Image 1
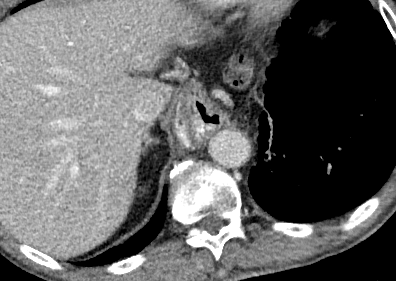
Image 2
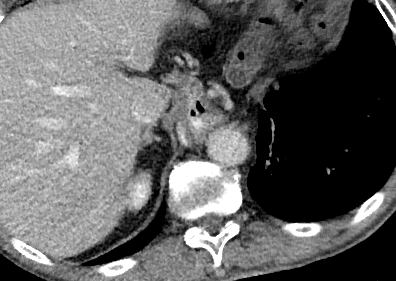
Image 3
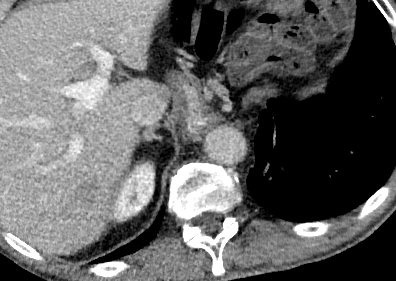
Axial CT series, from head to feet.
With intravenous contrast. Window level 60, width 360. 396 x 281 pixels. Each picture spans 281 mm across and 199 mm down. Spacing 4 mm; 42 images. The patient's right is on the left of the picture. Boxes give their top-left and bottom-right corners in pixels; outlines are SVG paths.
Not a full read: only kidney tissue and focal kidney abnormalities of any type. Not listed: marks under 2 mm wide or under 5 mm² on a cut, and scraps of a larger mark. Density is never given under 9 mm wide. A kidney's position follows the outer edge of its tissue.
The right kidney comes into view on image 2. No lesion is marked on images 1 to 3.
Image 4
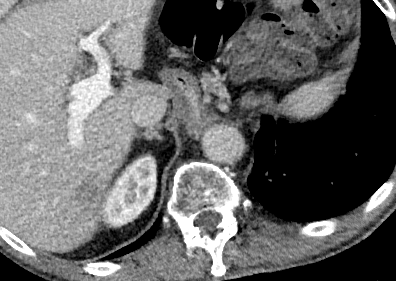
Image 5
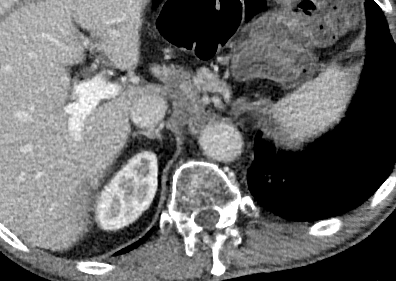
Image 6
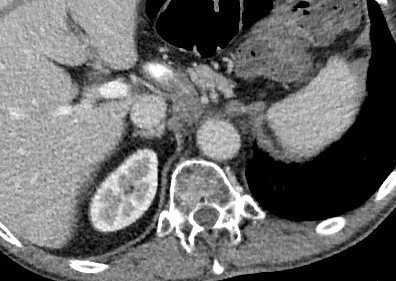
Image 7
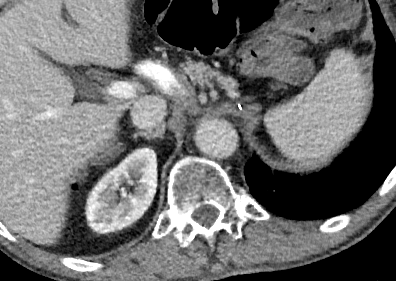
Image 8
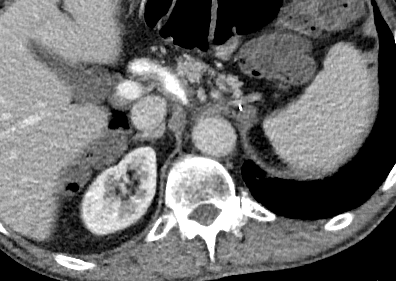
On image 8, right kidney x1=80 y1=145 x2=159 y2=238. No lesion is marked on images 4 to 8.
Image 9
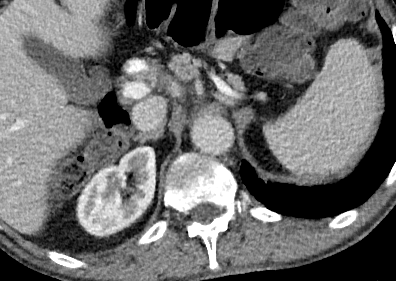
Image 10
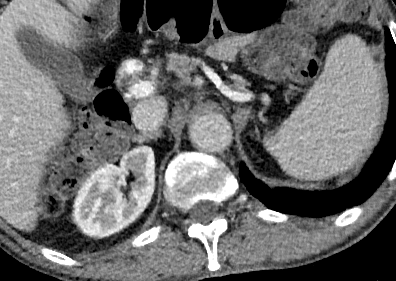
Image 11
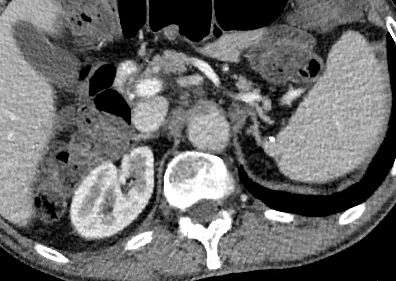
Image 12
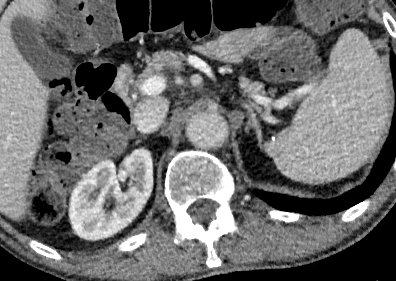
Image 11: right kidney x1=69 y1=144 x2=156 y2=241. No lesion is marked on images 9 to 12.
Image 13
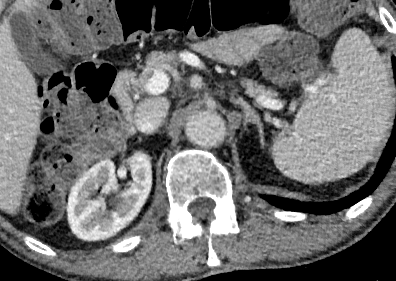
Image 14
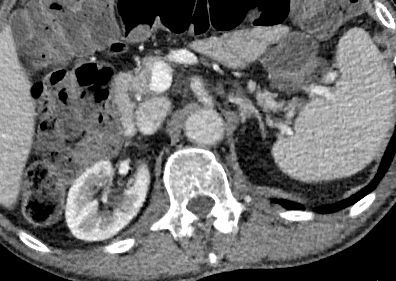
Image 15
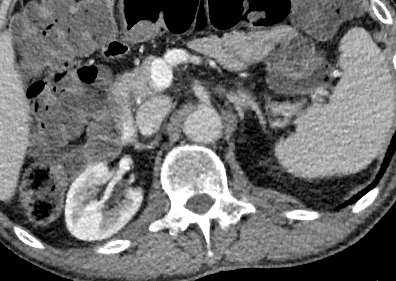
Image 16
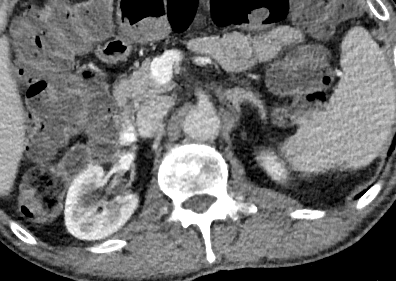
The left kidney comes into view on image 16. On image 16, right kidney outline M89 166H100L103 168L105 184L95 187V185L92 182L86 187V189L84 190L85 193L79 197V204L82 207L86 209L96 207V212L94 213L100 214L107 206L114 202L117 197H123L129 192L139 195V206L137 207L136 211L131 214L130 218L127 220V222L124 224L122 228L116 230L115 232L98 241H87L79 239L72 235L66 228L64 219V208L67 200V193L75 178Z and left kidney x1=255 y1=148 x2=289 y2=184. A lesion on the right continues beyond image 16.
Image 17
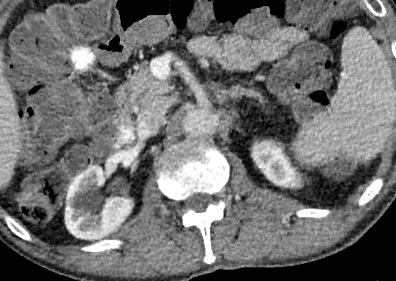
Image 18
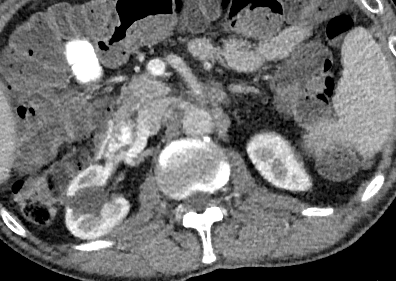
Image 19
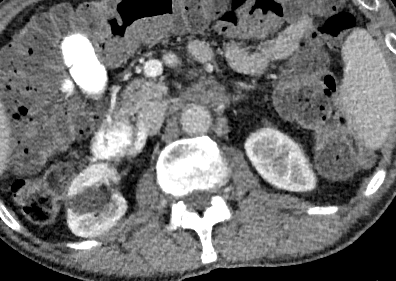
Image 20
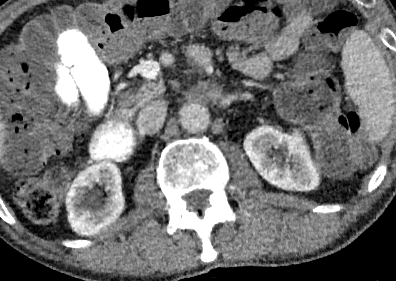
Image 18: right kidney outline M92 165H104L101 167L109 172V179L105 184L101 186L93 185L81 188L75 193L74 196L70 198L69 207L73 210V215L76 218H77L80 215H90L86 219V222L89 225L94 221H98L102 218L101 212L104 205L114 196L125 198L129 203V209L124 219L108 234L95 239H80L76 237L66 226V196L75 178L82 171L91 167Z and left kidney x1=245 y1=131 x2=313 y2=193. The right kidney shows a lesion that goes on past image 20.
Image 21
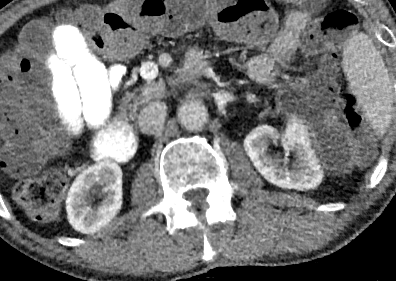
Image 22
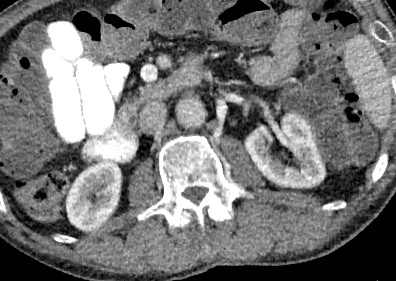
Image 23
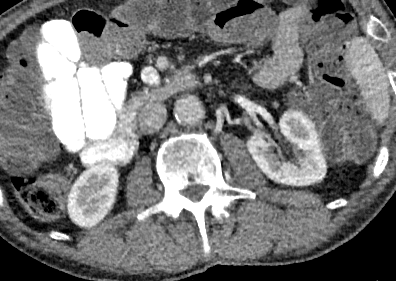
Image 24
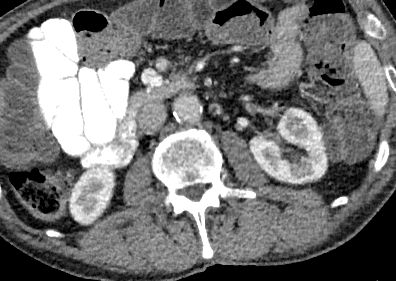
Image 23: right kidney x1=66 y1=162 x2=121 y2=230 and left kidney x1=245 y1=109 x2=328 y2=188. The right kidney has a lesion of 32 x 27 mm, at the junction of the lower third and middle third, seen from image 15 to 22; on image 18 it is at outline M105 184L106 186L104 190L108 192V197L109 199L111 197V196V200L104 206L102 210L101 213L102 219L99 221L92 222L91 223L92 224L89 225L86 223V218L90 216L89 215H81L78 218H75L73 216V211L69 208L70 197L73 196L75 192L80 188L92 185L102 186Z; about 25 HU inside, lower than the kidney tissue beside it (about 150 HU).
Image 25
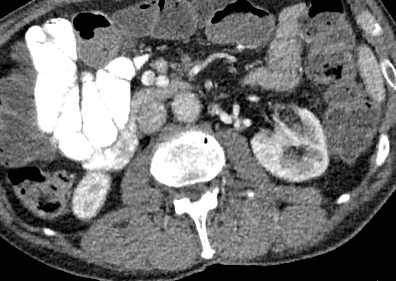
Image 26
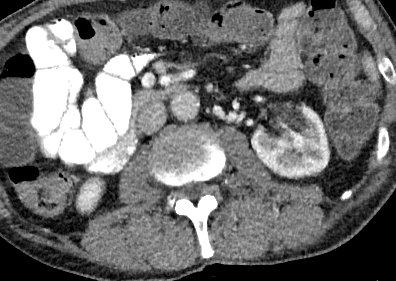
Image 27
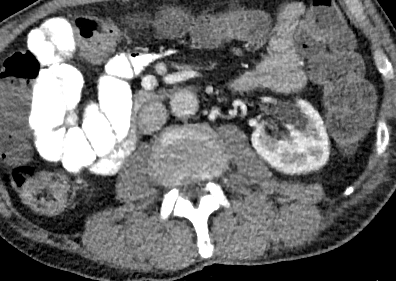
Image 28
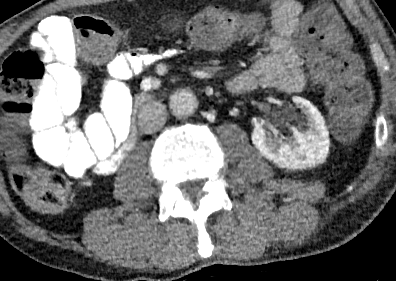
Image 27: left kidney x1=250 y1=97 x2=331 y2=176. No lesion is marked on images 25 to 28. The right kidney ends on image 26.
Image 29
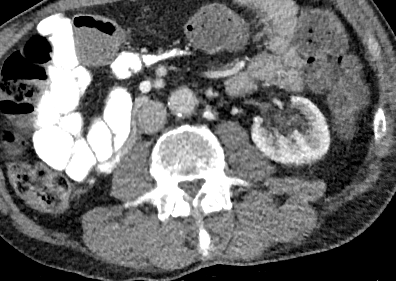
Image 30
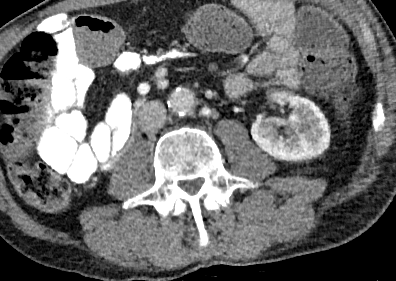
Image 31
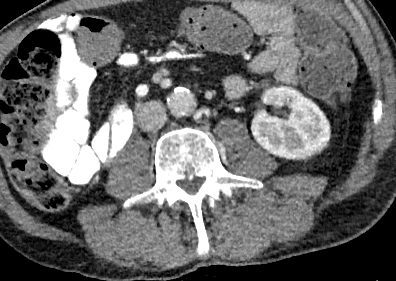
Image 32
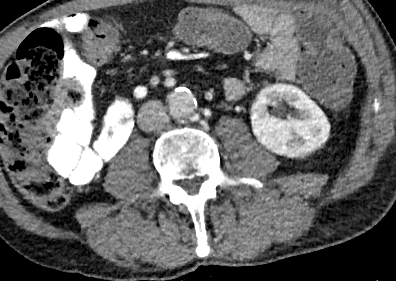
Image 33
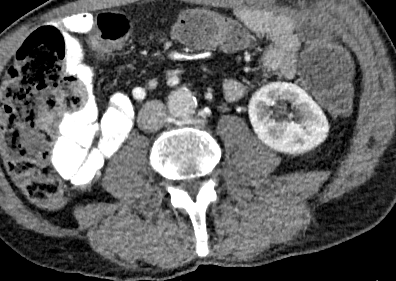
On image 30, left kidney x1=249 y1=89 x2=332 y2=163. Images 29 to 33: no lesion recorded.
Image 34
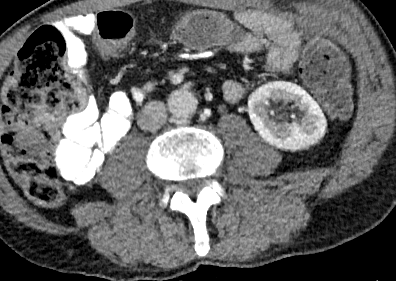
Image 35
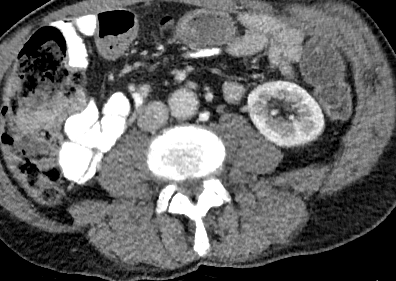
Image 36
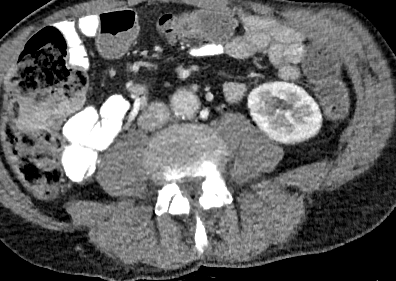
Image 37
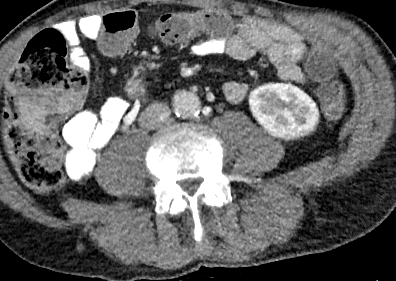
On image 36, left kidney x1=246 y1=79 x2=324 y2=146. Images 34 to 37: no lesion recorded.
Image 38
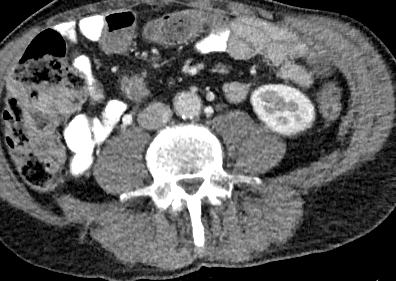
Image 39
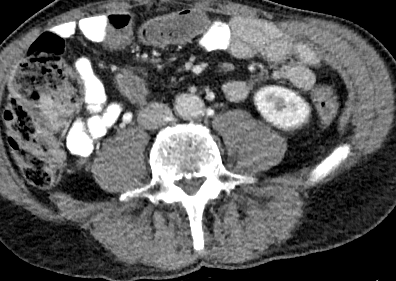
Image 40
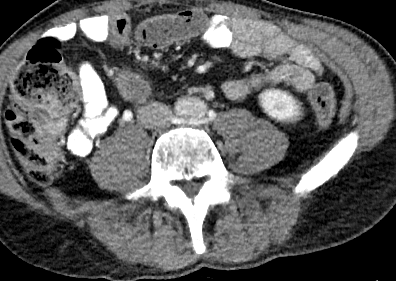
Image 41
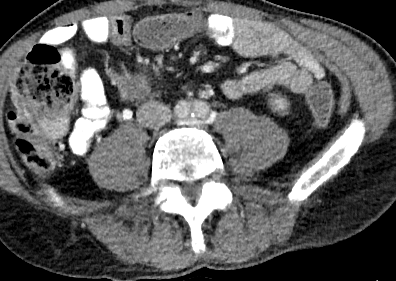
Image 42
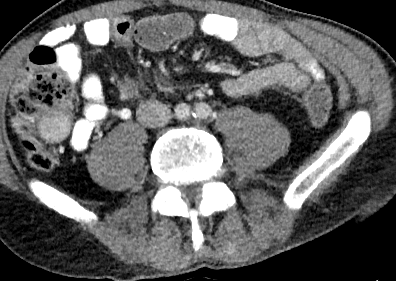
On image 38, left kidney x1=248 y1=82 x2=317 y2=138. No lesion is marked on images 38 to 42. The left kidney ends on image 41.
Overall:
Right kidney: about 11 cm long, about 150 mL of kidney tissue, one marked lesion.
The left kidney measures about 12 cm from pole to pole (tissue volume about 150 mL), with no marked lesions.